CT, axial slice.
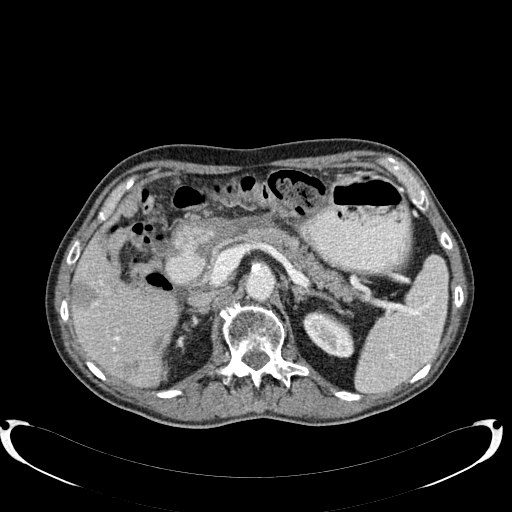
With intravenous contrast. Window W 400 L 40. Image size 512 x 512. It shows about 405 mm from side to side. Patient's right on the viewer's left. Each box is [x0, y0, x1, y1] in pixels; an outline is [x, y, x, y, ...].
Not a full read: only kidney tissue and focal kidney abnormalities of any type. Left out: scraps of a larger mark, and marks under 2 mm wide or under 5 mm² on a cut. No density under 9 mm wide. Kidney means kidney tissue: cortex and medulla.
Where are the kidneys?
The right kidney is not seen on this cut. Left kidney [301, 310, 356, 359]; the slice crosses its upper pole.
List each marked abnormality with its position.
No focal abnormality is marked in the left kidney on this image.